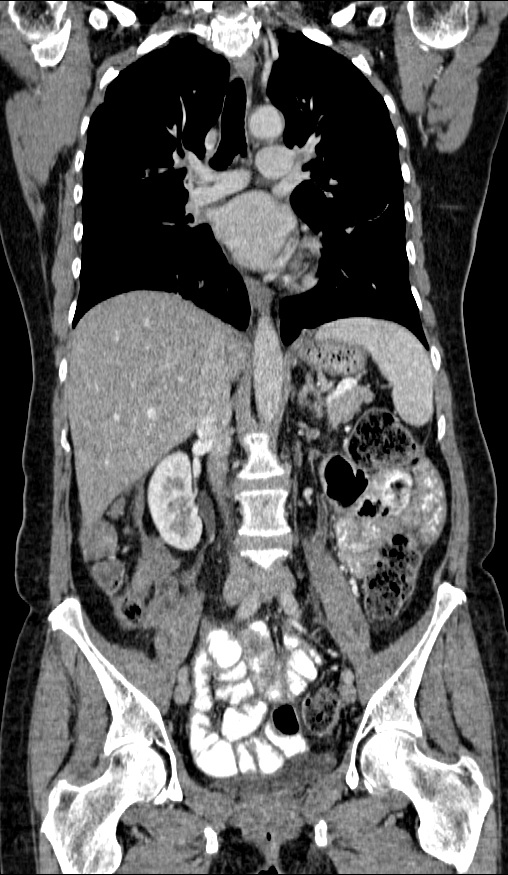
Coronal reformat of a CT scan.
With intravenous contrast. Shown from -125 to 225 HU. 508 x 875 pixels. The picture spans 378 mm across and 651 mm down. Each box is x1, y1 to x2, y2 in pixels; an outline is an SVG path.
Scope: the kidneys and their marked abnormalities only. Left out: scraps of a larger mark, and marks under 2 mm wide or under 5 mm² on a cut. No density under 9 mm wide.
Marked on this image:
Right kidney tissue: x1=147 y1=452 x2=205 y2=552. The left kidney is not seen on this cut.
The right kidney shows no marked focal lesion here.